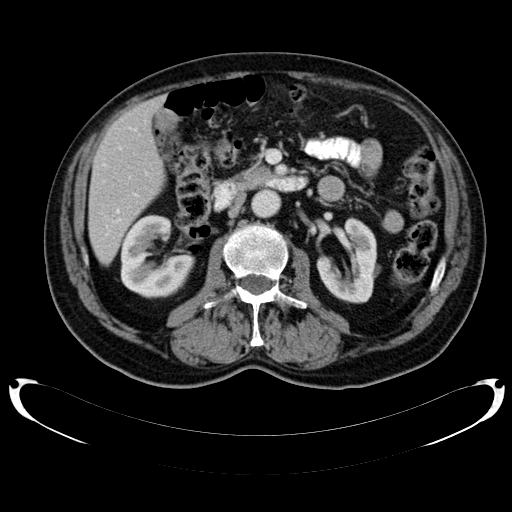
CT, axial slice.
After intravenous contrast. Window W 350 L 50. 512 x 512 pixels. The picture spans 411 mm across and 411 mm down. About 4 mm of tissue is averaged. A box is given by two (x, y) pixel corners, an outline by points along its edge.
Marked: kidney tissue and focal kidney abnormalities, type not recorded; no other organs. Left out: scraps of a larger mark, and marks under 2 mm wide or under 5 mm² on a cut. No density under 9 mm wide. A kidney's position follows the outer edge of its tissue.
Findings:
Right kidney (119, 213)-(196, 300). Left kidney tissue: (315, 216)-(379, 305), cut through its mid portion.
No focal abnormality is marked in either kidney on this image.